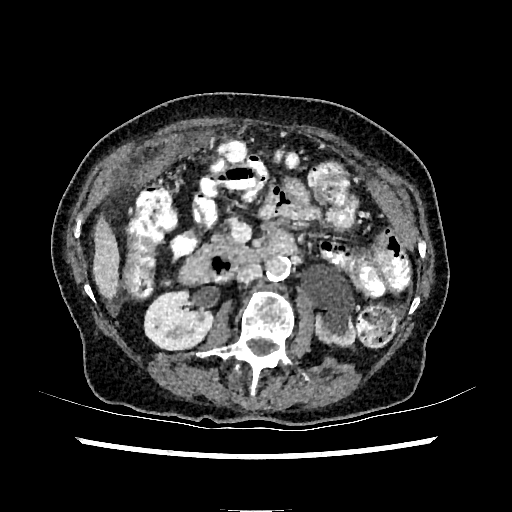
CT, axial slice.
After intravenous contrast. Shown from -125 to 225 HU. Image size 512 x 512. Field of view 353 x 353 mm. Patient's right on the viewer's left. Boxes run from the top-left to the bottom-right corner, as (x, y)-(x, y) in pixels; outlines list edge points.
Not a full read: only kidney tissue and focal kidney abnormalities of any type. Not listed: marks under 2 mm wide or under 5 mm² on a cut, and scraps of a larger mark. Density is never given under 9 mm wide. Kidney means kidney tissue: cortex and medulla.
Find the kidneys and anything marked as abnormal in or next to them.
Right kidney (143, 289)-(215, 352), cut through its mid portion. The left renal parenchyma is at (314, 312)-(357, 347); the slice crosses its lower pole.
No focal abnormality is recorded in either kidney on this cut.